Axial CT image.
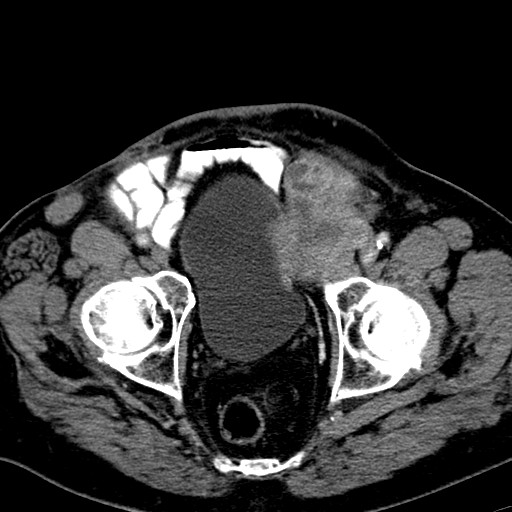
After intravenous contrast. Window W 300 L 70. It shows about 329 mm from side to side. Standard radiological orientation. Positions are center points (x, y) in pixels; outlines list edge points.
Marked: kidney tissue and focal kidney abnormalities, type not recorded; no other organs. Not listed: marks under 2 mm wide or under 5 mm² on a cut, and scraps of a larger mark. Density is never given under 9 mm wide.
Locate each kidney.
The slice lies below the level of the kidneys, by roughly 14 cm; no kidney tissue is cut.
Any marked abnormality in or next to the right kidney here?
No.
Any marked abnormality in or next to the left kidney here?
No.